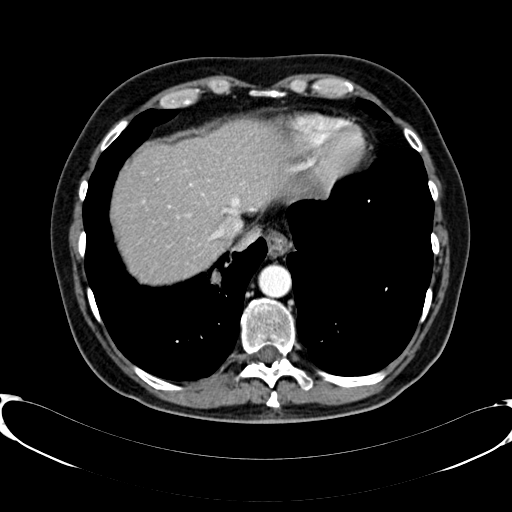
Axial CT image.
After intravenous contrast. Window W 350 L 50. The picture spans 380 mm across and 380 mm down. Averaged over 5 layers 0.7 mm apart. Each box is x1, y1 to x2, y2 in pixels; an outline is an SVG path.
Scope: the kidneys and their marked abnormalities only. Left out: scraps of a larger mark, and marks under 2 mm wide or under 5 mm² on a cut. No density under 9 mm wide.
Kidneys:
This slice is roughly 7 cm above the level of the kidneys and shows no kidney.